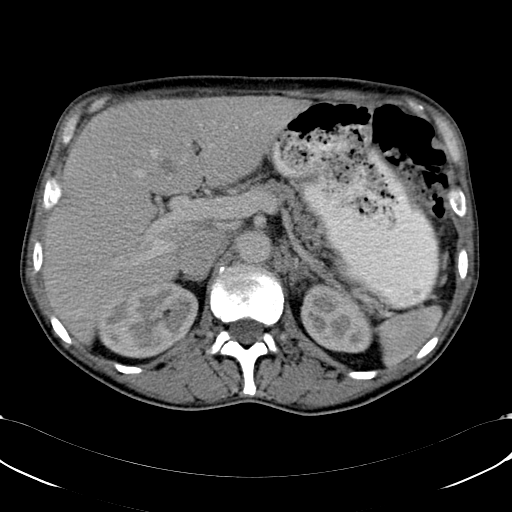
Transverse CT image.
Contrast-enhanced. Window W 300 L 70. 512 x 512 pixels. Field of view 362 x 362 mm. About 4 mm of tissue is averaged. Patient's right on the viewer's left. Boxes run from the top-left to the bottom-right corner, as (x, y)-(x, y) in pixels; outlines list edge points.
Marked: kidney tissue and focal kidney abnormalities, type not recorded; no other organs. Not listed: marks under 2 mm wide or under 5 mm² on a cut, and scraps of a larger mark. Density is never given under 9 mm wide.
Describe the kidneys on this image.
Right kidney tissue: (97, 282)-(200, 360); the slice crosses its upper pole. The left renal parenchyma is at (299, 282)-(374, 355), at the level of its upper pole.
No lesion is recorded in the right kidney on this cut.